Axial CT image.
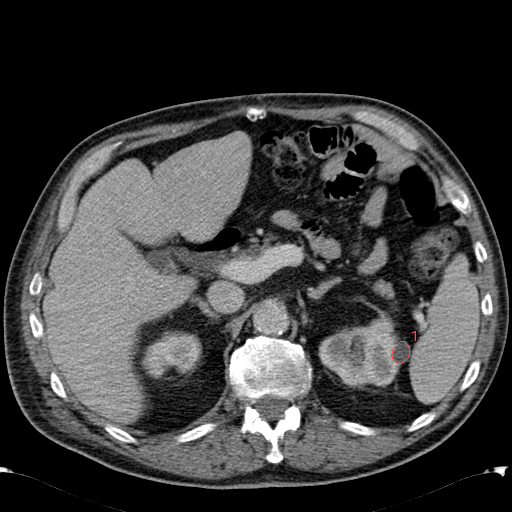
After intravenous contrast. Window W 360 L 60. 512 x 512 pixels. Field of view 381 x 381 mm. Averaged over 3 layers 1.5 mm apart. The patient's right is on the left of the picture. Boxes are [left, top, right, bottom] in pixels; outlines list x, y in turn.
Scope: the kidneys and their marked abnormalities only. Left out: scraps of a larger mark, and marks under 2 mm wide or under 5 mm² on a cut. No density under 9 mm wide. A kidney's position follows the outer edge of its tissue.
Right kidney [140, 330, 203, 380], cut through its upper pole. Left kidney tissue: outline [382, 319, 390, 319, 395, 326, 394, 335, 396, 340, 399, 342, 393, 354, 395, 360, 398, 362, 403, 361, 408, 355, 408, 347, 411, 348, 410, 358, 407, 362, 398, 368, 397, 374, 390, 384, 386, 386, 377, 386, 371, 383, 368, 383, 364, 385, 348, 386, 335, 372, 321, 363, 319, 357, 319, 348, 324, 340, 338, 332, 351, 331, 355, 330, 349, 328, 366, 327, 374, 321], at the level of its upper pole.
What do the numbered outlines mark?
1. 15 by 11 mm focal lesion of the left kidney, lateral part, mean about 15 HU, close to water in density.